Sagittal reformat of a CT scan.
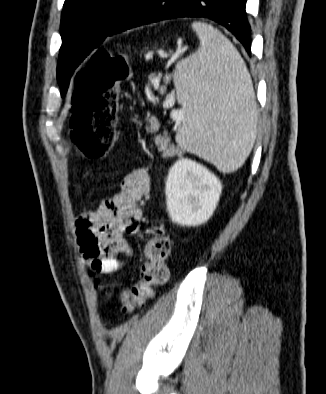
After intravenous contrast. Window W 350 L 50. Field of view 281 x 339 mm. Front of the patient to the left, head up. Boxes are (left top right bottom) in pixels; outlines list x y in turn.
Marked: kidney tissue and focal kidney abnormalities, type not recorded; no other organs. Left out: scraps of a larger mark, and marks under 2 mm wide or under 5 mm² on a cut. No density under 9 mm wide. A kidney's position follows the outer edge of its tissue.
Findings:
Left kidney tissue: outline (181 158 187 158 195 162 198 162 208 169 210 172 212 172 220 180 222 185 221 197 217 203 215 211 208 221 202 225 178 225 172 221 167 210 165 193 166 179 171 167 175 162).